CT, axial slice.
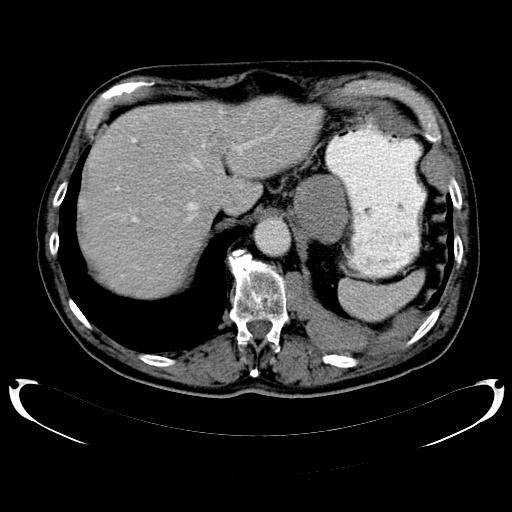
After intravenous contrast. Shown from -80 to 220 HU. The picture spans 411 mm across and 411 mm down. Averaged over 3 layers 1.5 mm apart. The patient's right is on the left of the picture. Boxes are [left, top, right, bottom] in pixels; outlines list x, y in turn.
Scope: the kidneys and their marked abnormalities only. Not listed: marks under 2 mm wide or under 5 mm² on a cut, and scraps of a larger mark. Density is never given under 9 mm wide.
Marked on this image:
No kidney is on this slice, which lies less than 3 cm above the level of the kidneys.